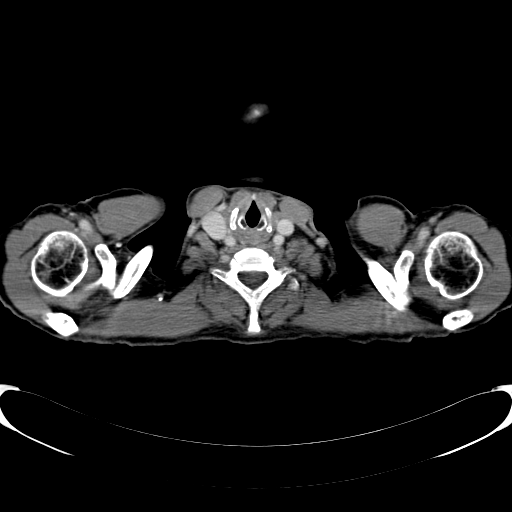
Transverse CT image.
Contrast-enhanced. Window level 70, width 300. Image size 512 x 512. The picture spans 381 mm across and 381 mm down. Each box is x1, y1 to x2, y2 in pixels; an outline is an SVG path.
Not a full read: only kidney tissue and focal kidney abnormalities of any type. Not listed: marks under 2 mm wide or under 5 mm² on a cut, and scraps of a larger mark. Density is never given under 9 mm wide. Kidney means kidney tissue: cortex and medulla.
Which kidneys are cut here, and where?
No kidney is on this slice, which lies about 26 cm above the level of the kidneys.
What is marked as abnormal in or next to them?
None.